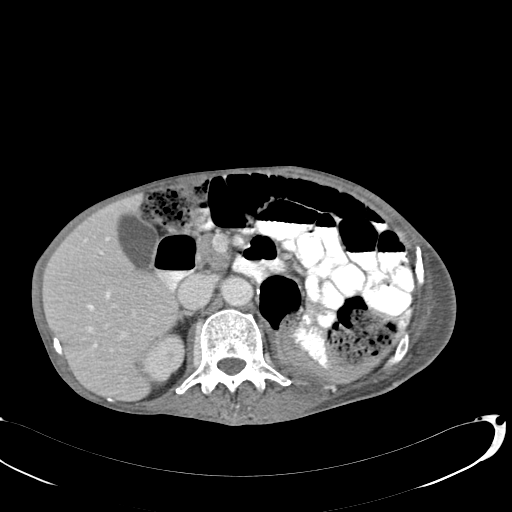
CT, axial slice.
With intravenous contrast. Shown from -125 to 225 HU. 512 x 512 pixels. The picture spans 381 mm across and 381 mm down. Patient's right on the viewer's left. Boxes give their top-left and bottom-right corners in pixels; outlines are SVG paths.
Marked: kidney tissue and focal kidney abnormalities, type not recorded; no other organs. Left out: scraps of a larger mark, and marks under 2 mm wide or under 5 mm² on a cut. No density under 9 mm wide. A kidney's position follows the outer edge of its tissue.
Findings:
The right renal parenchyma is at x1=141 y1=333 x2=187 y2=383, cut through its upper pole. The left kidney is not seen on this cut.
The right kidney shows no marked abnormality here.